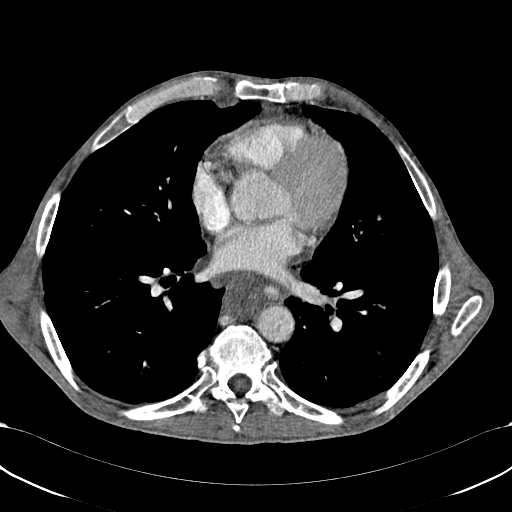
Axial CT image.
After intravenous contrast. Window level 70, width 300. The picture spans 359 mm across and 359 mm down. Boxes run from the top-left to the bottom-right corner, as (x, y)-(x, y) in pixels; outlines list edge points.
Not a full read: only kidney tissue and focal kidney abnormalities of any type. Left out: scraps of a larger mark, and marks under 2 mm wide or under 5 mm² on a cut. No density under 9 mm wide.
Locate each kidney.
No kidney is on this slice, which lies roughly 15 cm above the level of the kidney.
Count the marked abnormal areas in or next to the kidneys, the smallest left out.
None.